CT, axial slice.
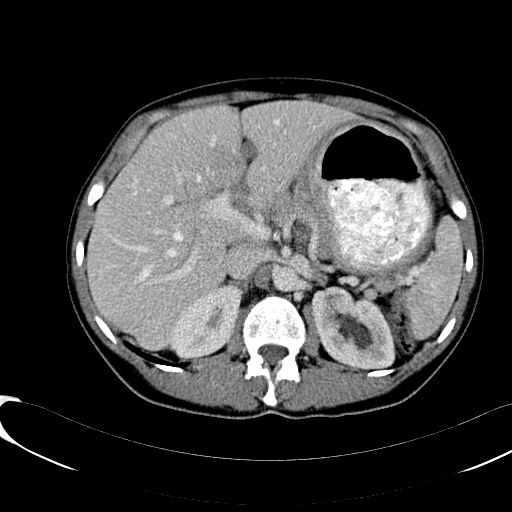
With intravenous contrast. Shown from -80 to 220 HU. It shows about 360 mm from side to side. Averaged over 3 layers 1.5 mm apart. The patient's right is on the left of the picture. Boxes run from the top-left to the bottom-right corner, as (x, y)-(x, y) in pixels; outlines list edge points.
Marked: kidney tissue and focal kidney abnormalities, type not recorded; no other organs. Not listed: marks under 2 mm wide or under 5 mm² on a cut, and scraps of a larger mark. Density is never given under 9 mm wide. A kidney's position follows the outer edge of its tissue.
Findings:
Right kidney tissue: (172, 284)-(243, 360), at the level of its upper third. Left kidney tissue: (310, 285)-(397, 371).
No lesion is recorded in either kidney on this cut.